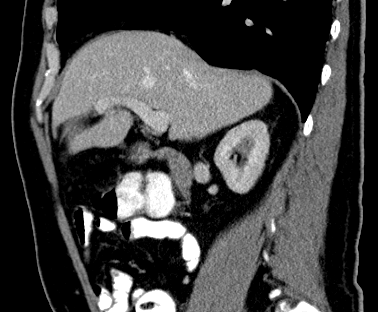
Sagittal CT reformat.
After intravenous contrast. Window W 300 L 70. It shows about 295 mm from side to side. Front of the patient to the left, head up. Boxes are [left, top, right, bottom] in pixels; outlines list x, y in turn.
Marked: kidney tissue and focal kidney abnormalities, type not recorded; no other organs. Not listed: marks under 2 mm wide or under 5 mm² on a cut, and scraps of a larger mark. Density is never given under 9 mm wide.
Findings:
Right kidney tissue: outline [249, 120, 259, 120, 266, 126, 269, 147, 264, 166, 255, 183, 248, 191, 244, 193, 236, 193, 228, 185, 228, 183, 214, 161, 214, 156, 216, 149, 228, 132].
No focal abnormality is marked in the right kidney on this image.